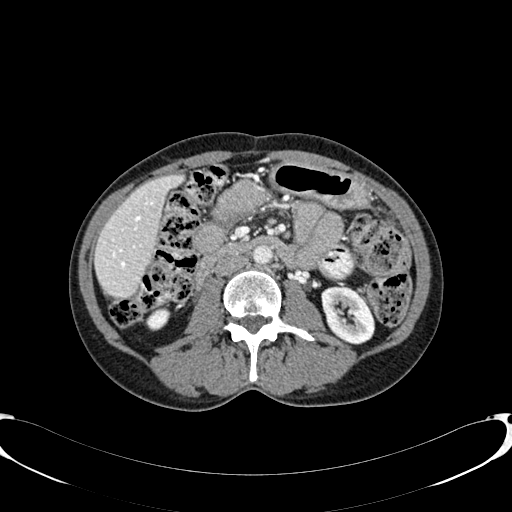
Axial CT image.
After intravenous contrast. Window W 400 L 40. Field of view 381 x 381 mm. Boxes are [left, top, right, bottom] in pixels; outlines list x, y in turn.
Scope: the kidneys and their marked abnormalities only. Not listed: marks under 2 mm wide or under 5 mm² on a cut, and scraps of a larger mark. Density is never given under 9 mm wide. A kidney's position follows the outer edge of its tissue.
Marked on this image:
The right renal parenchyma is at [144, 306, 173, 333], at the level of its lower third. Left kidney tissue: [319, 285, 377, 346].
No focal abnormality is marked in either kidney on this image.